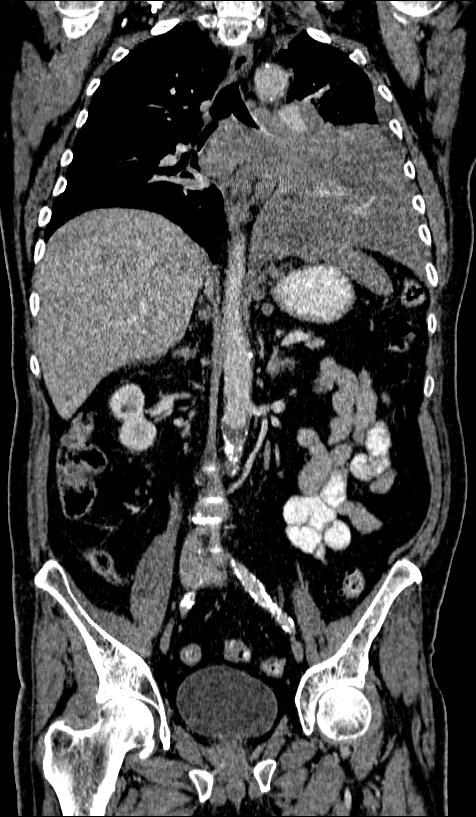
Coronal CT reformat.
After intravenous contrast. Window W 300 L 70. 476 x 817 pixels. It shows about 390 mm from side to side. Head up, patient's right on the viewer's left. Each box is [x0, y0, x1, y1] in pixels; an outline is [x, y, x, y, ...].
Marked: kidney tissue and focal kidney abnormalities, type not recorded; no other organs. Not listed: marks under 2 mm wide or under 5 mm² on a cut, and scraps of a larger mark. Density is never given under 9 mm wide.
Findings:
Right kidney tissue: [107, 382, 158, 455]. The left kidney is not seen on this cut.
- 0.8 x 0.6 cm focal lesion of the right kidney, middle third, at [119, 405, 130, 414].